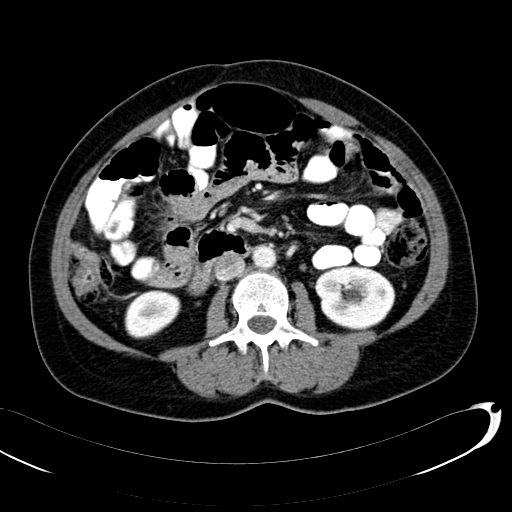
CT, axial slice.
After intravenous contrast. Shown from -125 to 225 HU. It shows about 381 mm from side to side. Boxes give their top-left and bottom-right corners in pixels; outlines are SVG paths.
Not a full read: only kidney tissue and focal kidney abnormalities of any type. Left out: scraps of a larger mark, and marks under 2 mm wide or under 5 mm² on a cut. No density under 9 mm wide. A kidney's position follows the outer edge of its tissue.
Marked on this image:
The right renal parenchyma is at x1=124 y1=289 x2=182 y2=339; the slice crosses its lower third. Left kidney x1=314 y1=264 x2=396 y2=331.
No focal abnormality is marked in either kidney on this image.